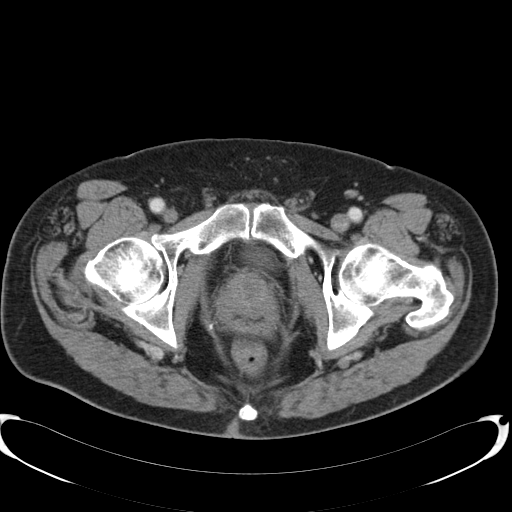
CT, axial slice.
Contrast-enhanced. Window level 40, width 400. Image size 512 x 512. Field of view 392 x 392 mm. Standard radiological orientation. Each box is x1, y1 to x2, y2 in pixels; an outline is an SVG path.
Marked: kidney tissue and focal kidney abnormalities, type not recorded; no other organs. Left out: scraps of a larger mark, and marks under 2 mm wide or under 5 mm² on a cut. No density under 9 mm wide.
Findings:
The slice lies below the level of the kidneys, by about 15 cm; no kidney tissue is cut.